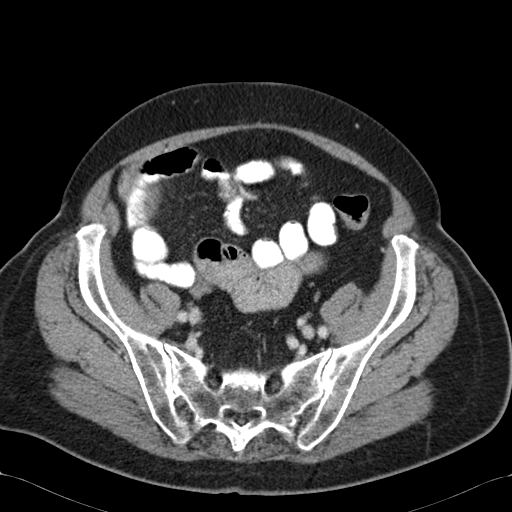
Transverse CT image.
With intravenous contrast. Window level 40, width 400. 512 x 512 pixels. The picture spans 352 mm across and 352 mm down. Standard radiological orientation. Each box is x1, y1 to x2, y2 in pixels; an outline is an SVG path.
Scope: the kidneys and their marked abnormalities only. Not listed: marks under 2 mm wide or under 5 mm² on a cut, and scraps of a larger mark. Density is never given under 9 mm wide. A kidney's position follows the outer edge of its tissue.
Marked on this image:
No kidney is on this slice, which lies roughly 8 cm below the level of the kidney.